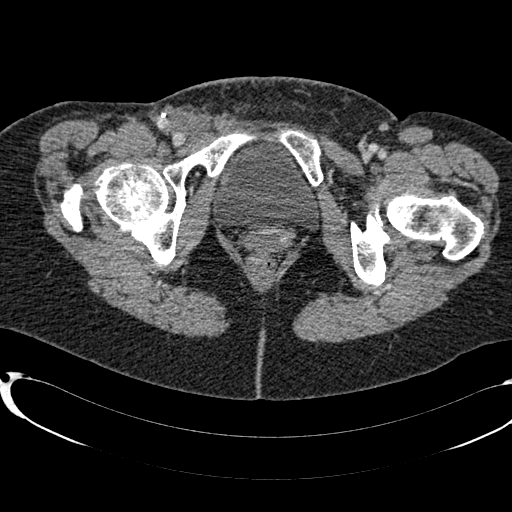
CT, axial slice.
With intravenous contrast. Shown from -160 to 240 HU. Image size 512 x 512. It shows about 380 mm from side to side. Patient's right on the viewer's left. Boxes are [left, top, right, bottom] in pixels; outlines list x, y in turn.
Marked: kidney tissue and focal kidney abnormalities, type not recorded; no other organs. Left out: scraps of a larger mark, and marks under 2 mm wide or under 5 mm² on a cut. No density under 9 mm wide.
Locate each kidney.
The slice lies below the level of the kidneys, by roughly 15 cm; no kidney tissue is cut.
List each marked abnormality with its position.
None.